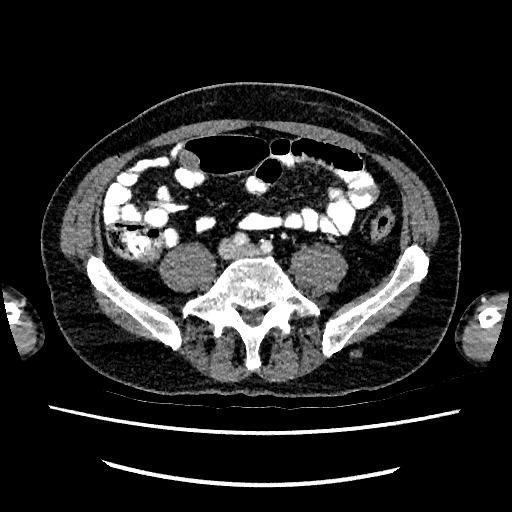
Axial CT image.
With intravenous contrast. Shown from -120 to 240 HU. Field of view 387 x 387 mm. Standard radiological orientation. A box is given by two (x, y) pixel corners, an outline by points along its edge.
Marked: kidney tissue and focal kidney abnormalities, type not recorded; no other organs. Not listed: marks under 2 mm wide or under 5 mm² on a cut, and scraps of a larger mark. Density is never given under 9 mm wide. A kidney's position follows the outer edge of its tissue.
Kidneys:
This slice is roughly 6 cm below the level of the kidney and shows no kidney.